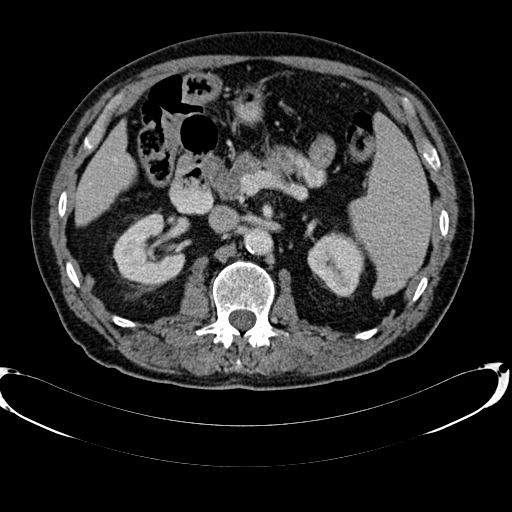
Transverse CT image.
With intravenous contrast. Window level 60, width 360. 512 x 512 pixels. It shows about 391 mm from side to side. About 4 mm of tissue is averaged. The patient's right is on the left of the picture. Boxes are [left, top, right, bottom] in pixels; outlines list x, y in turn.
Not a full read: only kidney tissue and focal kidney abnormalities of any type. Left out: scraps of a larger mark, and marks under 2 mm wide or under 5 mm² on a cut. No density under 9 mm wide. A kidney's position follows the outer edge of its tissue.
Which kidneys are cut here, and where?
Right kidney tissue: [112, 211, 187, 286]; the slice crosses its mid portion. The left renal parenchyma is at [306, 231, 366, 298], at the level of its upper pole.
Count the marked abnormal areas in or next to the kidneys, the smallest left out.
None.
No focal lesion is recorded in either kidney on this cut.